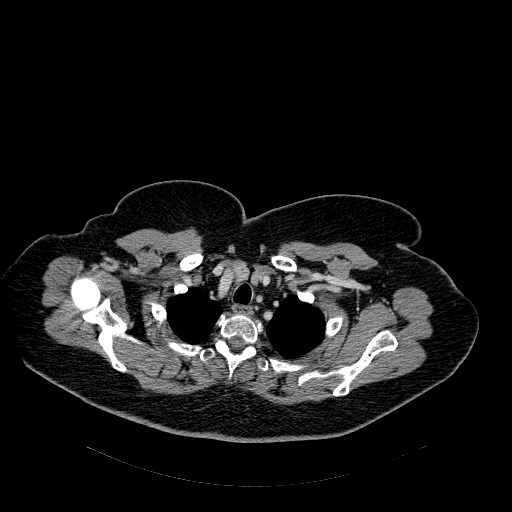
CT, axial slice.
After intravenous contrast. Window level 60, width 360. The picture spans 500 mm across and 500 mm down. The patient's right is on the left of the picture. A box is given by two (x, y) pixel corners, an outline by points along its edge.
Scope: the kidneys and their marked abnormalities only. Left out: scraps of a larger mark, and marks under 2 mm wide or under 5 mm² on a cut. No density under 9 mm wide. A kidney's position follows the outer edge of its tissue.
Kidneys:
The slice lies above the level of the kidneys, by roughly 23 cm; no kidney tissue is cut.